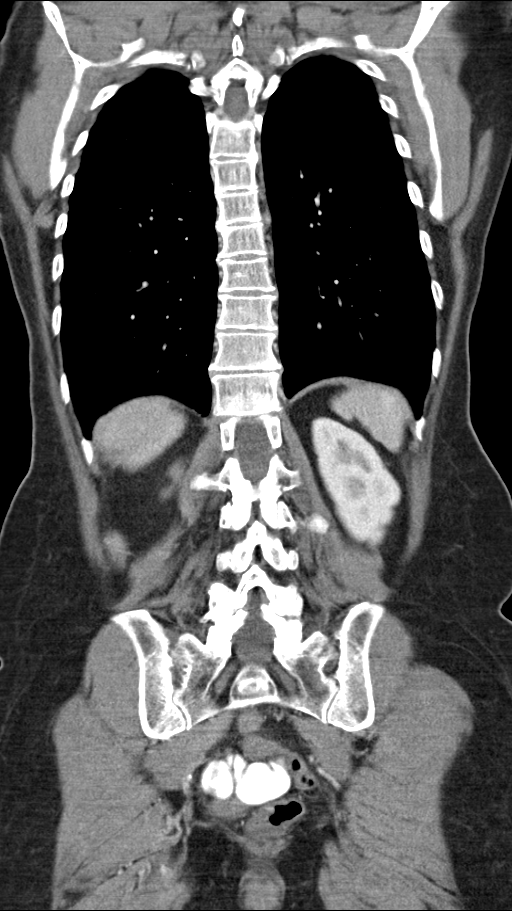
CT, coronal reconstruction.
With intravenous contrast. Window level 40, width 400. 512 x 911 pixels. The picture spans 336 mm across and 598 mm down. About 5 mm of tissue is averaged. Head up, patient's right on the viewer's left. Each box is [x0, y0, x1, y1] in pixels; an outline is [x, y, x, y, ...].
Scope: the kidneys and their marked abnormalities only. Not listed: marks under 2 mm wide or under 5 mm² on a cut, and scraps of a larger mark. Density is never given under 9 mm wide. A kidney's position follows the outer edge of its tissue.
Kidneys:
Only the very edge of the right kidney is cut. Left kidney tissue: outline [319, 418, 328, 418, 334, 420, 358, 432, 375, 449, 379, 458, 398, 485, 400, 491, 398, 502, 392, 509, 390, 522, 383, 528, 385, 532, 379, 541, 372, 542, 368, 540, 363, 542, 356, 540, 348, 531, 346, 526, 342, 522, 341, 517, 336, 512, 335, 501, 325, 485, 324, 480, 319, 471, 318, 454, 312, 433, 313, 422].
The left kidney shows no marked focal lesion here.